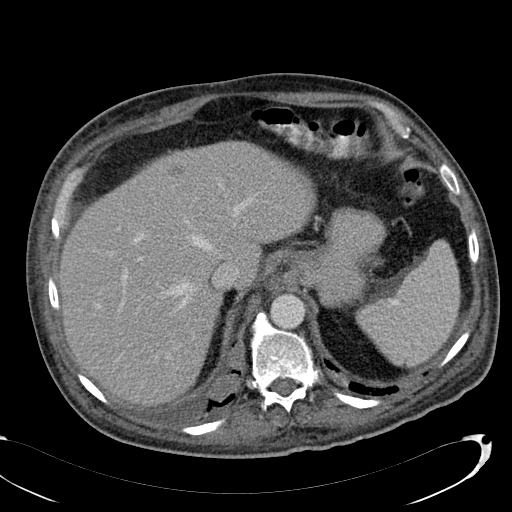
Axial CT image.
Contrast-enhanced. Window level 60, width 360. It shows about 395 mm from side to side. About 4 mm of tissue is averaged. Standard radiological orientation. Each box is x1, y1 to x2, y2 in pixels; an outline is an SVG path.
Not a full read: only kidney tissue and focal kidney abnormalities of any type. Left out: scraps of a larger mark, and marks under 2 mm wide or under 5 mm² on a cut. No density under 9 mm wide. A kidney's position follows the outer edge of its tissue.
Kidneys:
This slice is less than 3 cm above the level of the kidneys and shows no kidney.